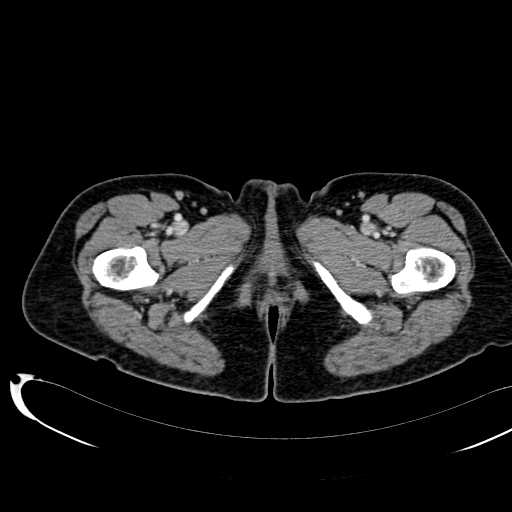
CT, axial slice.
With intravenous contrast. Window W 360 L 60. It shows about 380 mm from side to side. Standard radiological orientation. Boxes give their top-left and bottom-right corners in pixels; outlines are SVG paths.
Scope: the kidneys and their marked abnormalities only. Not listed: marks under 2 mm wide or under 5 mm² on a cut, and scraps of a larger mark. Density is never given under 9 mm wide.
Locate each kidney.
The slice lies below the level of the kidneys, by roughly 22 cm; no kidney tissue is cut.
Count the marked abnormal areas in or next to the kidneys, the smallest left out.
None.